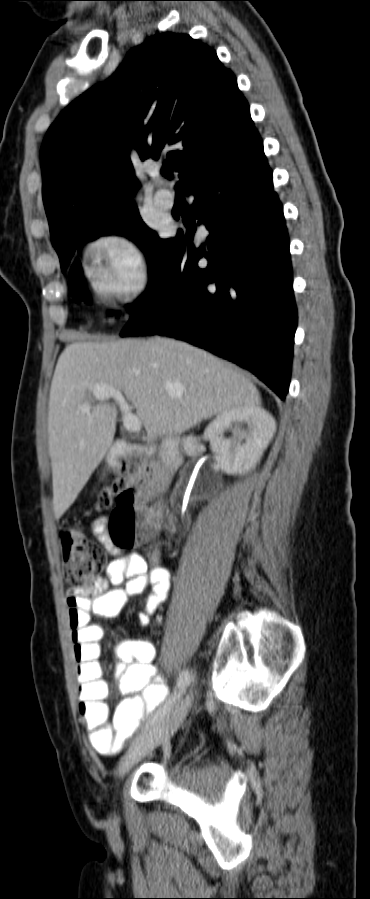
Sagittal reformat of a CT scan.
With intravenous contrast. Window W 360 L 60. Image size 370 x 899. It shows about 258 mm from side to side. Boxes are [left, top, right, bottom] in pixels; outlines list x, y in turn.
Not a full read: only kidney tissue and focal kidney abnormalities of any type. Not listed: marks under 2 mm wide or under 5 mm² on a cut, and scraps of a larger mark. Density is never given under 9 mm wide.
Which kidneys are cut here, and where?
Right kidney tissue: [202, 405, 278, 477].
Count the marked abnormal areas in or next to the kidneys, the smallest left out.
None.
No lesion is recorded in the right kidney on this cut.